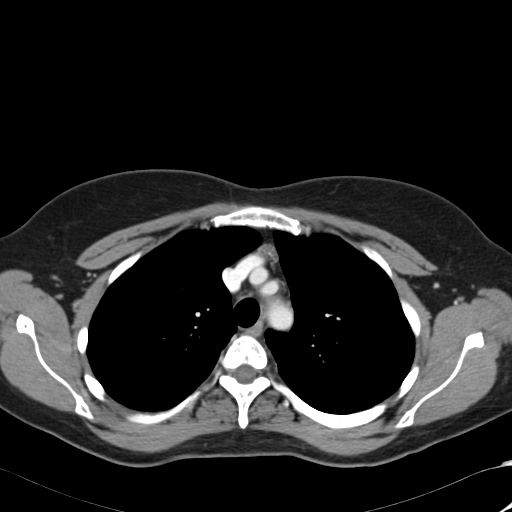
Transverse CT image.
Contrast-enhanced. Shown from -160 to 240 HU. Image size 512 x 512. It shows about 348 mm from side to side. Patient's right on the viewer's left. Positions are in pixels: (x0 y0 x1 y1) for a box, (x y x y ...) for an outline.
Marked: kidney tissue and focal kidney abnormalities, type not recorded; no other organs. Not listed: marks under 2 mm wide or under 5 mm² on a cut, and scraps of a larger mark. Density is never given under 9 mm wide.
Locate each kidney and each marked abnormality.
No kidney is on this slice, which lies about 19 cm above the level of the kidneys.